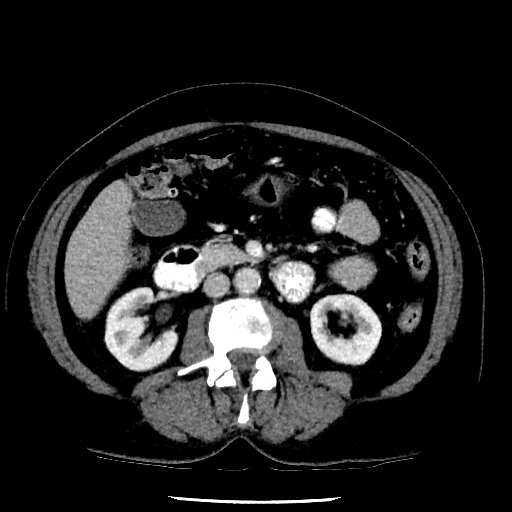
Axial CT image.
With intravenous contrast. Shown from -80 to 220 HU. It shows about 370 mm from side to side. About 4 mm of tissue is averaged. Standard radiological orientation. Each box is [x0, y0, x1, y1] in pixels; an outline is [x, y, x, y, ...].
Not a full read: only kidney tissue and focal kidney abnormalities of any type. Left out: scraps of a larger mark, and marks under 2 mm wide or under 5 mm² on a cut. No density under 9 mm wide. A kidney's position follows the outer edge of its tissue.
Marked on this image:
Right kidney tissue: outline [138, 288, 151, 288, 151, 291, 153, 293, 152, 299, 136, 313, 143, 326, 139, 335, 140, 337, 145, 341, 150, 341, 159, 338, 166, 331, 173, 331, 176, 334, 176, 343, 171, 354, 158, 365, 145, 370, 131, 370, 128, 367, 124, 366, 116, 358, 115, 354, 114, 357, 110, 350, 108, 349, 105, 342, 106, 319, 110, 312, 109, 309, 111, 312, 113, 306, 119, 300, 126, 296, 129, 296, 135, 291, 133, 289], at the level of its interpolar region. Left kidney tissue: outline [329, 295, 353, 295, 366, 303, 373, 310, 374, 314, 377, 317, 378, 316, 378, 320, 381, 323, 382, 327, 381, 339, 374, 355, 371, 358, 360, 363, 346, 363, 336, 361, 326, 356, 315, 342, 311, 331, 310, 313, 316, 302].
No lesion is recorded in either kidney on this cut.